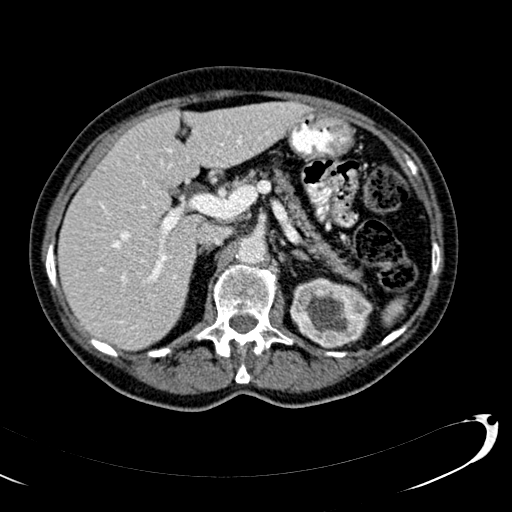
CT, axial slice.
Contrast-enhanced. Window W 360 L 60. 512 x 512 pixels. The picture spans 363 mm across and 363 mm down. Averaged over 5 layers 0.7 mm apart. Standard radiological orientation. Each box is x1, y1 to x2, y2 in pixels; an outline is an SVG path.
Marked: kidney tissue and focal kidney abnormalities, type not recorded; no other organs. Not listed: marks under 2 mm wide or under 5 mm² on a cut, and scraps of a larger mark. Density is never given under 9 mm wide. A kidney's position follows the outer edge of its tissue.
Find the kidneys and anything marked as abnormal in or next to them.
No right kidney on this image. Left kidney tissue: x1=288 y1=276 x2=374 y2=350.
The left kidney shows no marked abnormality here.